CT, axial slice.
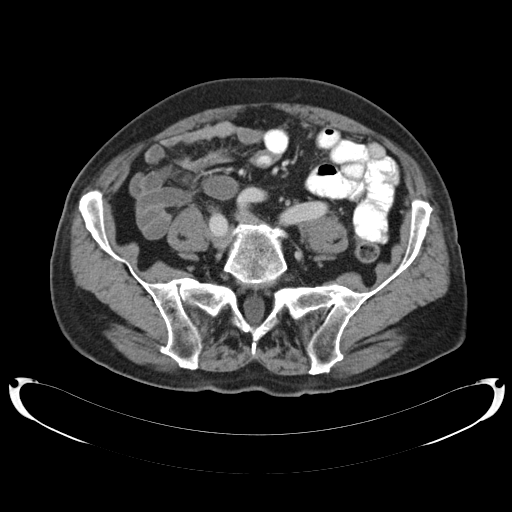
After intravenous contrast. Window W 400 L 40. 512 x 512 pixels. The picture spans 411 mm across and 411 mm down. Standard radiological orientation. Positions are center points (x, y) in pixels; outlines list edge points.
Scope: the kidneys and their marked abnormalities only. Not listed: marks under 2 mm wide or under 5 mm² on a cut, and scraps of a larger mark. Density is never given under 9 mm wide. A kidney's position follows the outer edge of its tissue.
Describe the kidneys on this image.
The slice lies below the level of the kidneys, by about 4 cm; no kidney tissue is cut.